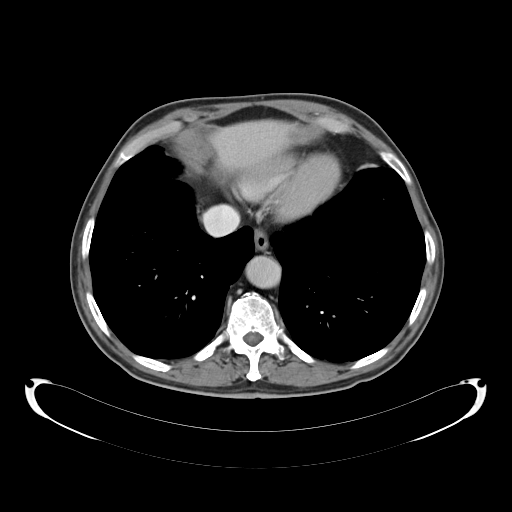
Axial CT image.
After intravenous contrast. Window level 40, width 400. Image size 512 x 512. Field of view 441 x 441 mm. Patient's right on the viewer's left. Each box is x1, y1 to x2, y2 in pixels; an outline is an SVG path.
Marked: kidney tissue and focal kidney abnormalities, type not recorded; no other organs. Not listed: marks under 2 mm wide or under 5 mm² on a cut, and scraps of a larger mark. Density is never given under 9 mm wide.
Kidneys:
This slice is about 4 cm above the level of the kidneys and shows no kidney.